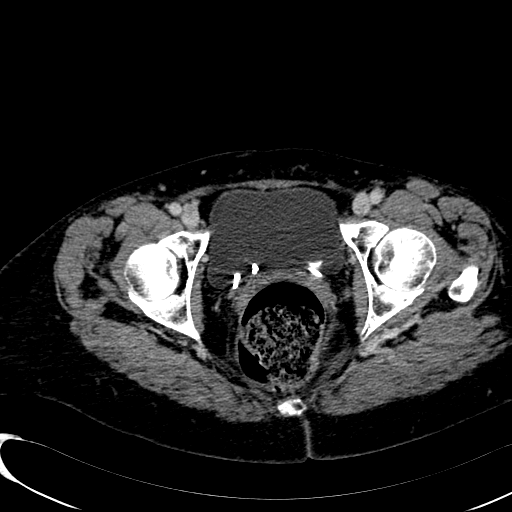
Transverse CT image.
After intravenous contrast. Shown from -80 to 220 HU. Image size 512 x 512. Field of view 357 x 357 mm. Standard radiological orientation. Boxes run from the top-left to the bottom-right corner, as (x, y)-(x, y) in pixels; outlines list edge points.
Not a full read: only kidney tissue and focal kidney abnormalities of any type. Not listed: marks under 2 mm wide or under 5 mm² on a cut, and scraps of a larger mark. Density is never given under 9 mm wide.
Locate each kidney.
No kidney is on this slice, which lies roughly 16 cm below the level of the kidneys.
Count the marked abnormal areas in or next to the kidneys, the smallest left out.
None.